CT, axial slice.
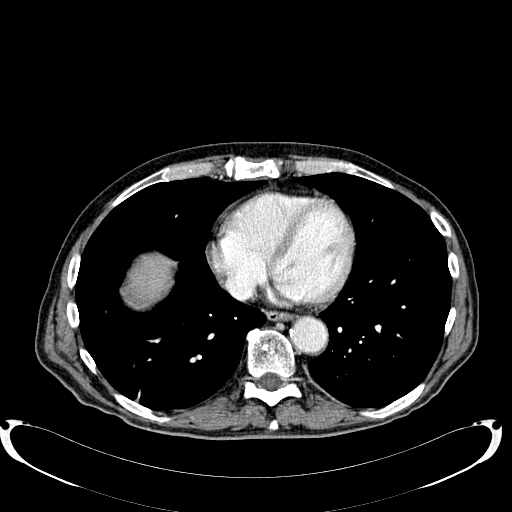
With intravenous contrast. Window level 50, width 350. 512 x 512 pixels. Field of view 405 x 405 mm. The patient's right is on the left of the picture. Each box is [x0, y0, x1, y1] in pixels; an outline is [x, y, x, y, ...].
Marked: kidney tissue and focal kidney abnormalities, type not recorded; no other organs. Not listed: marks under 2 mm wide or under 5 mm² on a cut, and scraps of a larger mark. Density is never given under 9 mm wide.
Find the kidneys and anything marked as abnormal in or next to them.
No kidney is on this slice, which lies roughly 11 cm above the level of the kidney.